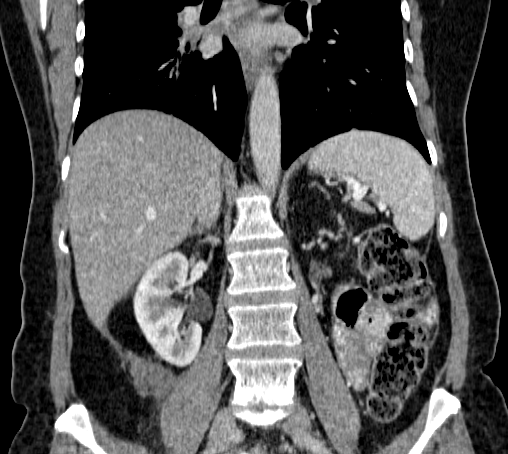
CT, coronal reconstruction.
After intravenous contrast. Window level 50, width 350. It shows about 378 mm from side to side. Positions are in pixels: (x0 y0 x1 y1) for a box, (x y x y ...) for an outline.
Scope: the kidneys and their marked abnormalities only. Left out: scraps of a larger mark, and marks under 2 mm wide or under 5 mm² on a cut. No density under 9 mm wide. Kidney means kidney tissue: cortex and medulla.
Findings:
The right renal parenchyma is at (132 250 204 369). No left kidney on this image.
No focal lesion is recorded in the right kidney on this cut.